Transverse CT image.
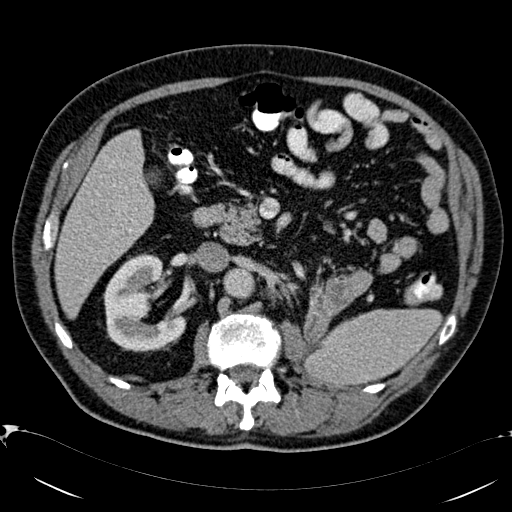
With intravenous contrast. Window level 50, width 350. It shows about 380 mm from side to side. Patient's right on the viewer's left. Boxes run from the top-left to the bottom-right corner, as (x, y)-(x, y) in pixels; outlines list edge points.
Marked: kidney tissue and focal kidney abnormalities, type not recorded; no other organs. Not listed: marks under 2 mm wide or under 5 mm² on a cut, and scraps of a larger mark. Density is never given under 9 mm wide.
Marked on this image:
Right kidney tissue: (103, 253)-(187, 354), at the level of its mid portion. The left renal fossa holds no kidney.
The right kidney shows no marked focal lesion here.